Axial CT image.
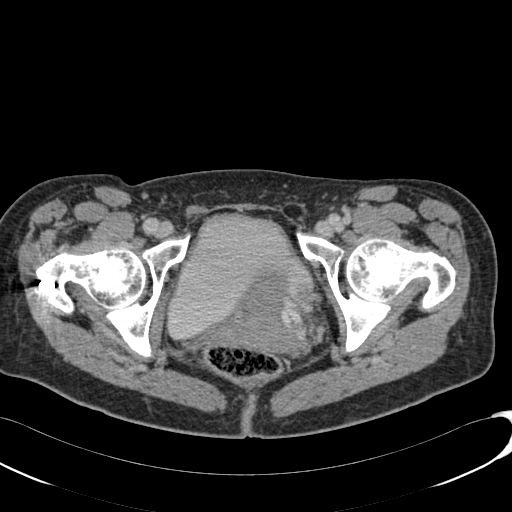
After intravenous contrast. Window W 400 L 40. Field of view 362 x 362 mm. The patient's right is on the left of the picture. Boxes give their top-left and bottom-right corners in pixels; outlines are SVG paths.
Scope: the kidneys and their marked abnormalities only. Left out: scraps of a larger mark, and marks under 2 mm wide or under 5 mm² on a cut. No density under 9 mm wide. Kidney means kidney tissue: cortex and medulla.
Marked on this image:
This slice is about 20 cm below the level of the kidneys and shows no kidney.